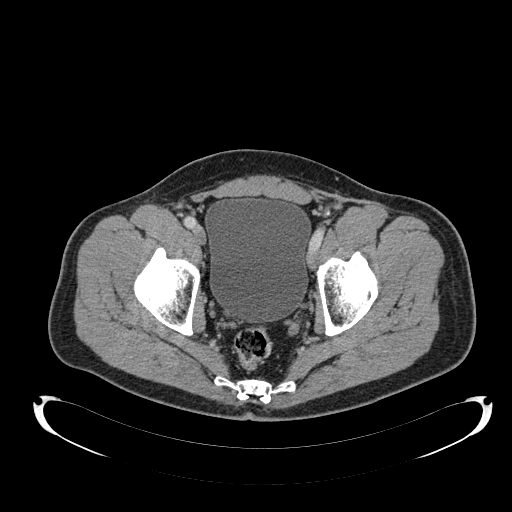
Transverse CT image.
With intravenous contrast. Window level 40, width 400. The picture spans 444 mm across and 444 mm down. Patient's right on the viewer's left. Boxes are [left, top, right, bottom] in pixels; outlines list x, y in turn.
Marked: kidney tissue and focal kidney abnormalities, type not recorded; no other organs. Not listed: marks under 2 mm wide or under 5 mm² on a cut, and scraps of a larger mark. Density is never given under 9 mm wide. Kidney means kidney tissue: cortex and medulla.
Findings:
This slice is roughly 14 cm below the level of the kidneys and shows no kidney.